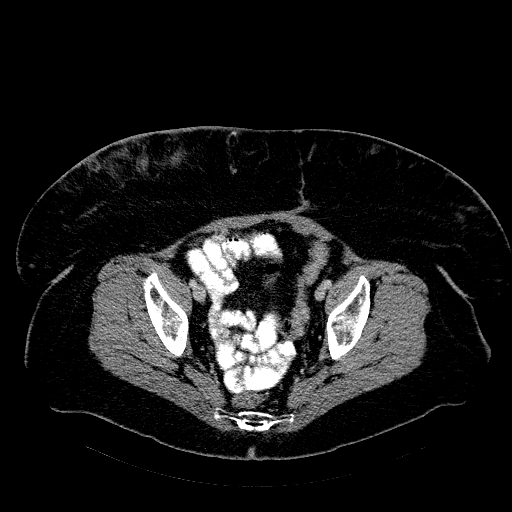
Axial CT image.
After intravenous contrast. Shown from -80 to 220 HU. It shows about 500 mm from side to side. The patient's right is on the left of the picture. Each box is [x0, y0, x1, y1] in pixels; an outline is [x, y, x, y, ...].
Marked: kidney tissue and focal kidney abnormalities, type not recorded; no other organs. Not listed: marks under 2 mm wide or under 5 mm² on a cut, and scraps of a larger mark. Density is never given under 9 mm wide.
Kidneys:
The slice lies below the level of the kidneys, by roughly 16 cm; no kidney tissue is cut.